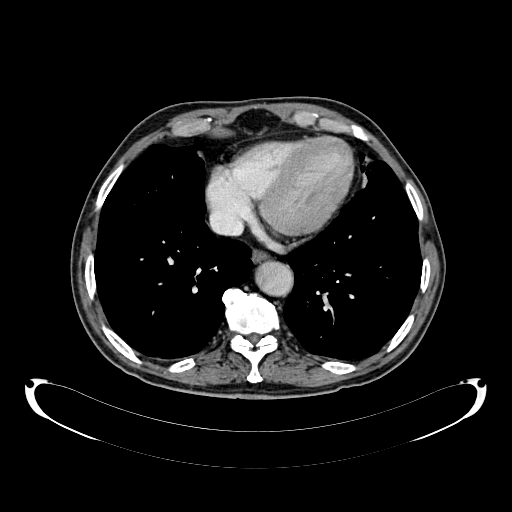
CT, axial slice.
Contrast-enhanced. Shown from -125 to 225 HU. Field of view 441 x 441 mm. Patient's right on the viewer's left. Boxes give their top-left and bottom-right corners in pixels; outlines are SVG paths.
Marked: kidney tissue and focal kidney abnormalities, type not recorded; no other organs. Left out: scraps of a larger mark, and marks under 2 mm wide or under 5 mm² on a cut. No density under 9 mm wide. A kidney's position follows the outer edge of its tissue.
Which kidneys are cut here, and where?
This slice is roughly 6 cm above the level of the kidneys and shows no kidney.
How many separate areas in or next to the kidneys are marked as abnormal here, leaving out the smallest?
None.